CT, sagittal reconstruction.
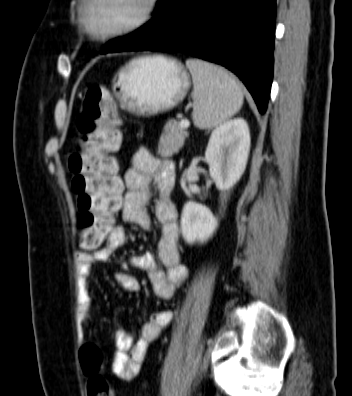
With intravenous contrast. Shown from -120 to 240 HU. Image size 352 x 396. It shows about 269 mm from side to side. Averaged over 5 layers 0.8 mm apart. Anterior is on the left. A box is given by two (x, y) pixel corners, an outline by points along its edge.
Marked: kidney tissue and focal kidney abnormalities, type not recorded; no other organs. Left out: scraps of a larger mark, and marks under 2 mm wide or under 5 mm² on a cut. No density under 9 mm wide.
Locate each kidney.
Left kidney tissue: in two parts, outline (187, 202) (195, 202) (197, 204) (203, 204) (207, 206) (217, 218) (217, 227) (215, 231) (203, 243) (188, 243) (183, 237) (181, 229) (181, 218) (184, 206) and outline (236, 118) (243, 118) (249, 128) (251, 138) (250, 151) (245, 169) (241, 177) (232, 190) (228, 194) (223, 195) (217, 188) (211, 177) (209, 166) (206, 161) (206, 151) (212, 133) (220, 125).
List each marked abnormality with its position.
No abnormality is recorded in the left kidney on this cut.